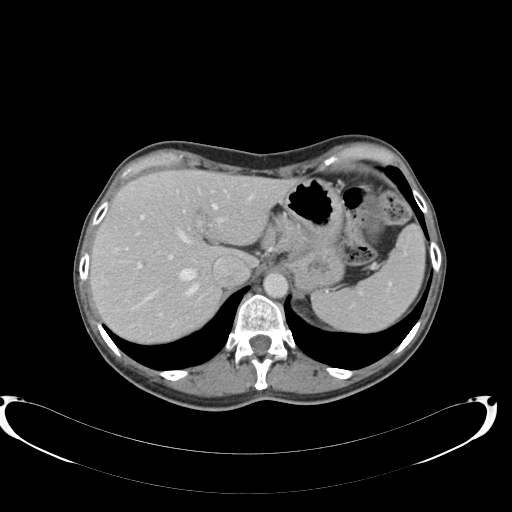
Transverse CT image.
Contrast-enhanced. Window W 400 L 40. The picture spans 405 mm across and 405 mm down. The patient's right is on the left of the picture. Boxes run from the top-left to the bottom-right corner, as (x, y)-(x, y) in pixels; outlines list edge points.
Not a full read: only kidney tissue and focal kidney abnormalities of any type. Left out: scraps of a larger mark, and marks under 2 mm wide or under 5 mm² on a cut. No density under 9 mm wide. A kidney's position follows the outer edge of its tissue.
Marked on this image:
No kidney is on this slice, which lies less than 3 cm above the level of the kidney.